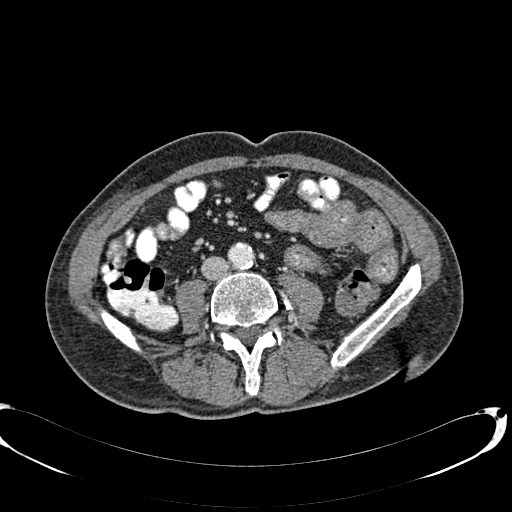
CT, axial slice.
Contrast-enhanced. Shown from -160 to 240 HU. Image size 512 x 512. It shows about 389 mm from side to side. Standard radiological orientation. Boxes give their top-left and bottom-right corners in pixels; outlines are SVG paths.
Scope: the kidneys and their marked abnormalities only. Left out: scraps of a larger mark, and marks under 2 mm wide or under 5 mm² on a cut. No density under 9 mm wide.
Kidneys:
No kidney is on this slice, which lies less than 3 cm below the level of the kidney.